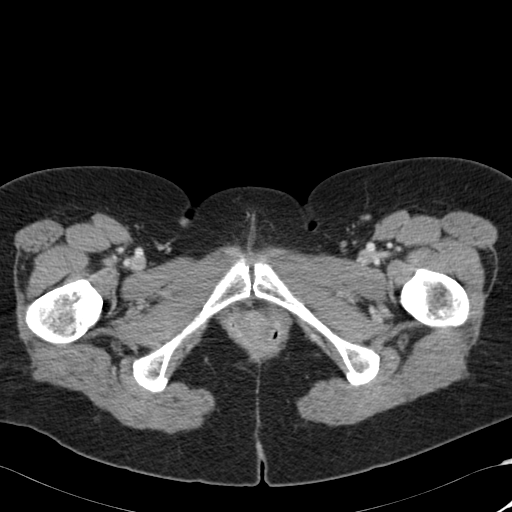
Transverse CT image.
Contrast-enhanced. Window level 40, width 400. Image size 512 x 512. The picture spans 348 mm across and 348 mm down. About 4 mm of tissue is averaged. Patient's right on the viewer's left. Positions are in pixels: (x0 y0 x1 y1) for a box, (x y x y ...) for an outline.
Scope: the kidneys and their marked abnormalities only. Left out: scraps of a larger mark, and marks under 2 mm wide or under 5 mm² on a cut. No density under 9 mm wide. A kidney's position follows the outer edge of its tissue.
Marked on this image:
No kidney is on this slice, which lies roughly 18 cm below the level of the kidneys.